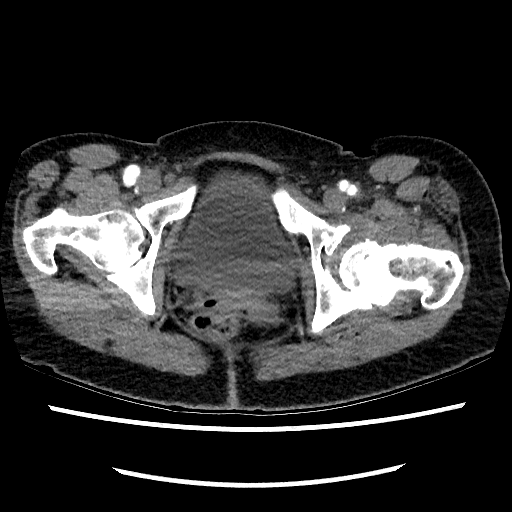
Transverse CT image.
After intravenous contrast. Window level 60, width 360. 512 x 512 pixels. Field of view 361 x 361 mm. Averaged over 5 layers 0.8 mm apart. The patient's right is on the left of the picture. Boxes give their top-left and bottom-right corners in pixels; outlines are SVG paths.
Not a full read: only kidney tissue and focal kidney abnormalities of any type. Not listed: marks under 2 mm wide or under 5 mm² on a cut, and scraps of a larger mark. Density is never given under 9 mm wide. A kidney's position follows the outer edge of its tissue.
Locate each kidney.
The slice lies below the level of the kidneys, by about 15 cm; no kidney tissue is cut.
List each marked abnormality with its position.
None.